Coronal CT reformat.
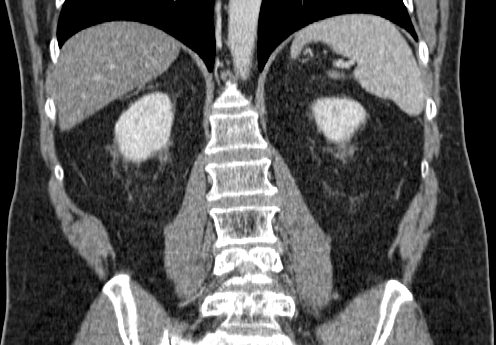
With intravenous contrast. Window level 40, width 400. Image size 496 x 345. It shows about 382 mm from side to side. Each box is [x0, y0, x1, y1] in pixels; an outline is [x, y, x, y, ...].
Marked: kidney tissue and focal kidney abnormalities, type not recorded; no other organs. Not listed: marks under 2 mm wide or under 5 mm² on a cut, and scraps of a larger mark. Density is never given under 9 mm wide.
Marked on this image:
Right kidney tissue: outline [151, 92, 162, 92, 165, 94, 170, 94, 172, 106, 174, 109, 172, 126, 173, 130, 168, 138, 167, 144, 161, 150, 153, 152, 142, 162, 133, 164, 127, 161, 125, 154, 120, 150, 119, 142, 115, 136, 115, 123, 125, 109, 127, 109, 138, 99]. Left kidney tissue: outline [325, 97, 344, 97, 347, 99, 354, 99, 364, 110, 365, 117, 361, 119, 359, 122, 361, 126, 356, 128, 352, 136, 347, 140, 346, 146, 335, 146, 335, 144, 327, 138, 317, 127, 317, 124, 314, 119, 313, 108, 317, 106, 317, 100].
No focal lesion is recorded in either kidney on this cut.